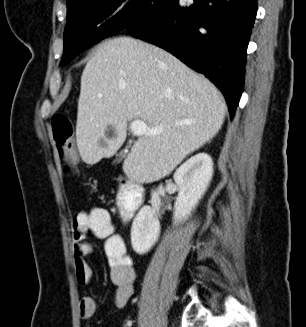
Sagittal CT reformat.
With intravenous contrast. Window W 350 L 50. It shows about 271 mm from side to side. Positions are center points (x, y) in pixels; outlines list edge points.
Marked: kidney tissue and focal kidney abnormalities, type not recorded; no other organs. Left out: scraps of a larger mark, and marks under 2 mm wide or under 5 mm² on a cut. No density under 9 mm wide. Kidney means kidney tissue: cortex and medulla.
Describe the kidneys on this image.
Right kidney tissue: in two parts, outline (145, 206) (153, 207) (155, 211) (155, 215) (160, 222) (160, 234) (153, 247) (145, 254) (139, 254) (133, 249) (131, 244) (131, 227) (140, 210) and outline (199, 152) (206, 152) (212, 158) (213, 175) (205, 194) (201, 198) (195, 209) (187, 217) (179, 220) (174, 217) (174, 207) (179, 193) (177, 186) (174, 182) (174, 173) (183, 163).
The right kidney shows no marked focal lesion here.